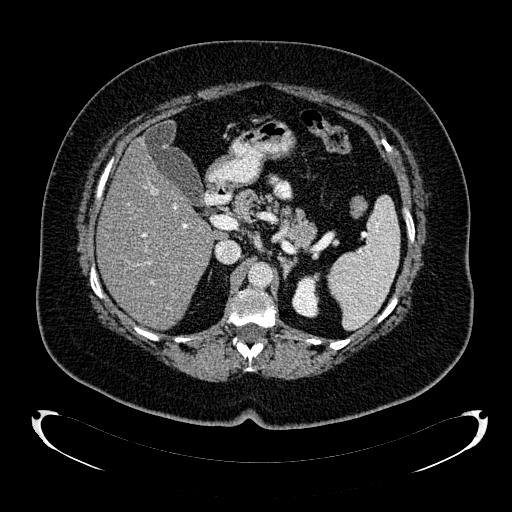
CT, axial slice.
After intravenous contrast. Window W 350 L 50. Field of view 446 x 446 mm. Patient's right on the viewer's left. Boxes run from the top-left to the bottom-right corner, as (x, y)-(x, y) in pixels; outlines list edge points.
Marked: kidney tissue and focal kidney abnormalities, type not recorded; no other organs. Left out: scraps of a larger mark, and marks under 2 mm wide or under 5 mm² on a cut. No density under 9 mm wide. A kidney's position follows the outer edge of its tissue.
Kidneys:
The right kidney ends at about this level. Left kidney (291, 272)-(320, 319), at the level of its upper pole.